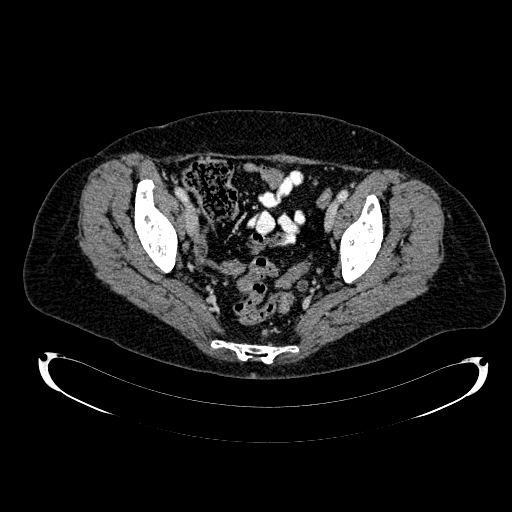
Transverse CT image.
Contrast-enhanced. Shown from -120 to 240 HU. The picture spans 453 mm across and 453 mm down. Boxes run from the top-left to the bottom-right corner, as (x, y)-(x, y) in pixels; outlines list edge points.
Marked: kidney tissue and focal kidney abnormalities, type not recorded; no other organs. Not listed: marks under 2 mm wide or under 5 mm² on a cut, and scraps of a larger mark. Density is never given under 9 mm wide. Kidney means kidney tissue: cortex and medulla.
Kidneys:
This slice is about 11 cm below the level of the kidneys and shows no kidney.